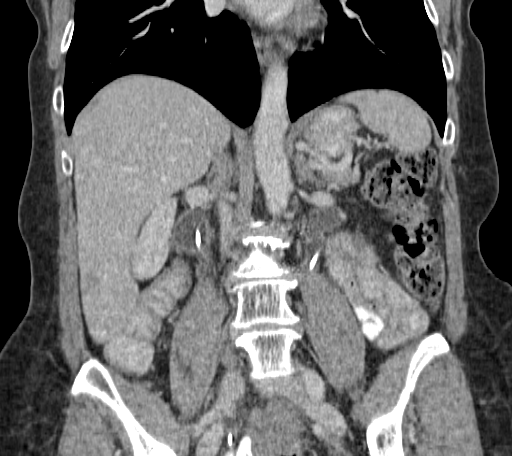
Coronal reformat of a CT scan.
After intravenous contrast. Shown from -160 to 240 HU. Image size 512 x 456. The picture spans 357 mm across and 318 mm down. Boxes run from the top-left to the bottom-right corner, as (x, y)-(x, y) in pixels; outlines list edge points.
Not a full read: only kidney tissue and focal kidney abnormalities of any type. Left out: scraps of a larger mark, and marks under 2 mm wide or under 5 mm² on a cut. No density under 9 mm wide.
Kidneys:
Right kidney tissue: outline (171, 198) (177, 199) (177, 207) (175, 212) (174, 225) (172, 227) (172, 232) (169, 236) (169, 250) (165, 264) (162, 266) (162, 269) (159, 273) (153, 277) (142, 280) (136, 275) (135, 264) (133, 262) (136, 255) (136, 239) (141, 233) (141, 230) (145, 222) (151, 216) (153, 211) (158, 207) (158, 205) (166, 200) (170, 200). The left kidney is not seen on this cut.
No lesion is recorded in the right kidney on this cut.